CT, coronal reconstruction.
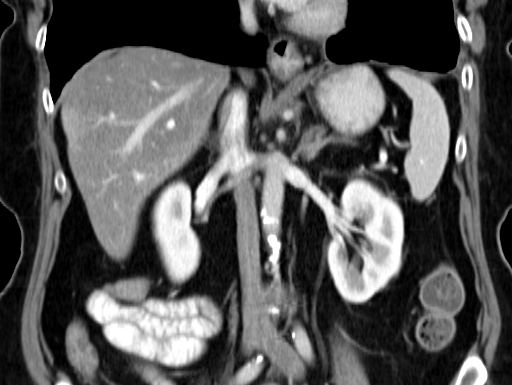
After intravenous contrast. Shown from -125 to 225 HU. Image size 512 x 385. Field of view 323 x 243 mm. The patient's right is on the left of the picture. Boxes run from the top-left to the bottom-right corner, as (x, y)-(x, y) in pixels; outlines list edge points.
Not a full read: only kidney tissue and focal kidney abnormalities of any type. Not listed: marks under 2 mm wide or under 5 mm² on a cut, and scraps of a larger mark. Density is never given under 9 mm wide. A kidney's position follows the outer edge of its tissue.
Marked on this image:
Right kidney (152, 182)-(201, 282). Left kidney (326, 179)-(405, 305).
No focal abnormality is marked in either kidney on this image.